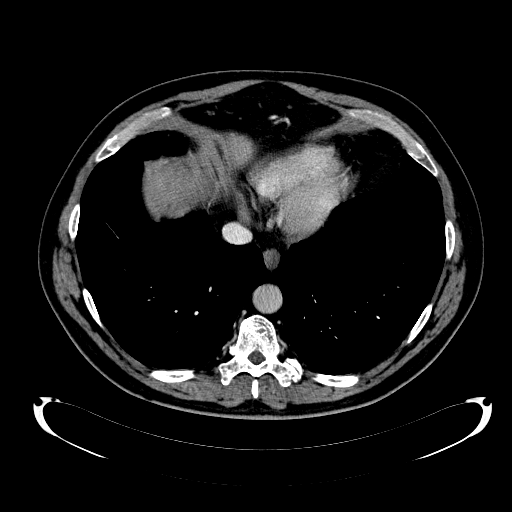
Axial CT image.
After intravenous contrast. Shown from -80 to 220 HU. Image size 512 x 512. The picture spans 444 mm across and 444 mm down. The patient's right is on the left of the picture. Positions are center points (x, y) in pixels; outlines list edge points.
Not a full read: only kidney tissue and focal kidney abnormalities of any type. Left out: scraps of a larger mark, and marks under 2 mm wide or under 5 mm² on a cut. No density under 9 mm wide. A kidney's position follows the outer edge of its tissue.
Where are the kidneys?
No kidney is on this slice, which lies roughly 8 cm above the level of the kidneys.
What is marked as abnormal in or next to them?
None.